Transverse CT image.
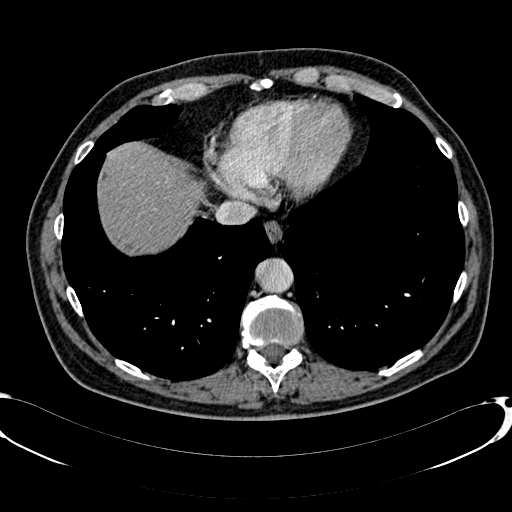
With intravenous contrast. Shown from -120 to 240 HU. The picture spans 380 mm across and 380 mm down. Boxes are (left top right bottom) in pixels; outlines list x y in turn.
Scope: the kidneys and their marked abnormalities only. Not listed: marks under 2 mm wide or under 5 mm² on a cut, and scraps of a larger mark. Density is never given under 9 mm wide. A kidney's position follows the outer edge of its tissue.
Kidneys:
The slice lies above the level of the kidneys, by about 3 cm; no kidney tissue is cut.